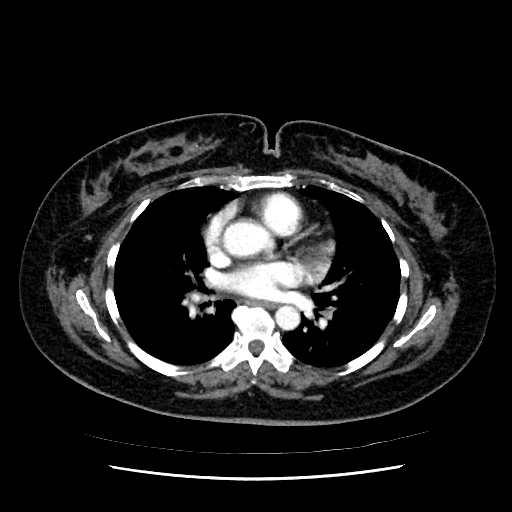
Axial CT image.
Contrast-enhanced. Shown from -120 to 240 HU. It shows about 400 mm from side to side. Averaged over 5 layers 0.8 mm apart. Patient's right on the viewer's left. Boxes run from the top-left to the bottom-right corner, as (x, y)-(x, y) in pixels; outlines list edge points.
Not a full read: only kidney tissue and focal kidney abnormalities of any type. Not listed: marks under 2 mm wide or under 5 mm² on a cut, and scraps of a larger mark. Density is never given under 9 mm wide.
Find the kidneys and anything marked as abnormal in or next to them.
This slice is roughly 12 cm above the level of the kidneys and shows no kidney.